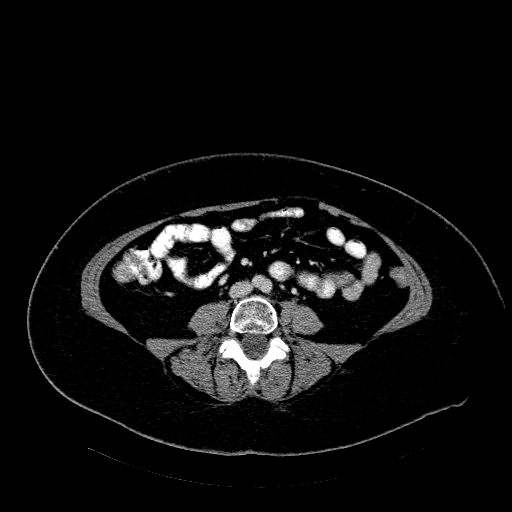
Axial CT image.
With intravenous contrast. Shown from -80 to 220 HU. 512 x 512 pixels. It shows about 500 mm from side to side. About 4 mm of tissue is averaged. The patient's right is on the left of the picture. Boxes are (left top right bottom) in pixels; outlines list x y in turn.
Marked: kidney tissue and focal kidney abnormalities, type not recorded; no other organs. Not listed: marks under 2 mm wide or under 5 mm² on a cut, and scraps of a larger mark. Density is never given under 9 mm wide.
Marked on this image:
No kidney is on this slice, which lies roughly 3 cm below the level of the kidneys.